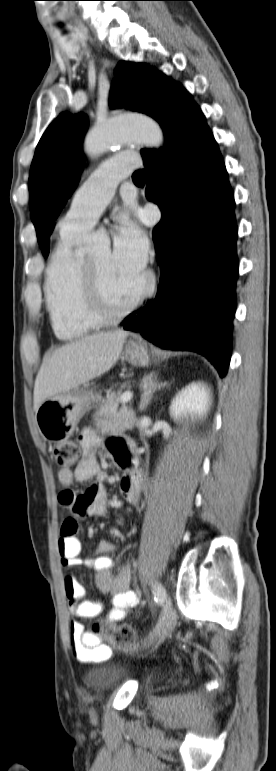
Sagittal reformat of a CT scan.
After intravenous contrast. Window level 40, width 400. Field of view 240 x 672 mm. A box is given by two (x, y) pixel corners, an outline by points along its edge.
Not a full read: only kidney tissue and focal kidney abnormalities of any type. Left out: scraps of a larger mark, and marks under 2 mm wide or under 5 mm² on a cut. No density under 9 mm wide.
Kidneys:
Left kidney tissue: outline (196, 381) (205, 382) (206, 386) (213, 391) (213, 396) (210, 398) (209, 410) (205, 416) (200, 420) (185, 419) (183, 417) (181, 419) (173, 420) (171, 416) (171, 409) (169, 405) (179, 393) (179, 391) (189, 383).
The left kidney shows no marked abnormality here.